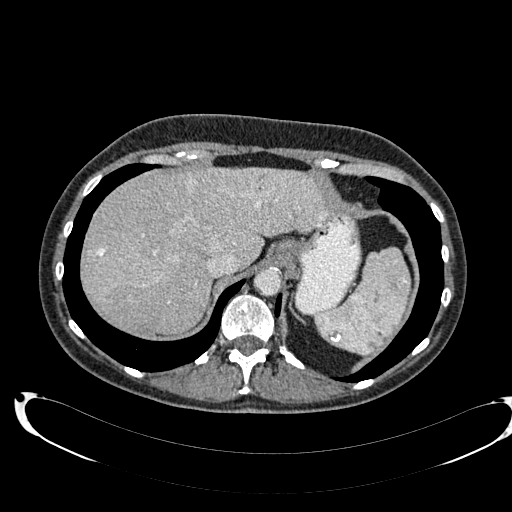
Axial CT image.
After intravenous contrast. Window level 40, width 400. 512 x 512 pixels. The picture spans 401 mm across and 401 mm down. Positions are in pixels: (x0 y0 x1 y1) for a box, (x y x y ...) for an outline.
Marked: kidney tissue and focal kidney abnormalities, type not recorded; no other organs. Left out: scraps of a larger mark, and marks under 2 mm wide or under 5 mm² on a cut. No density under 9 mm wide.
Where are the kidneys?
No kidney is on this slice, which lies less than 3 cm above the level of the kidneys.
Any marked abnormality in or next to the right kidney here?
No.
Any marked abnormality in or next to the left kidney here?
No.